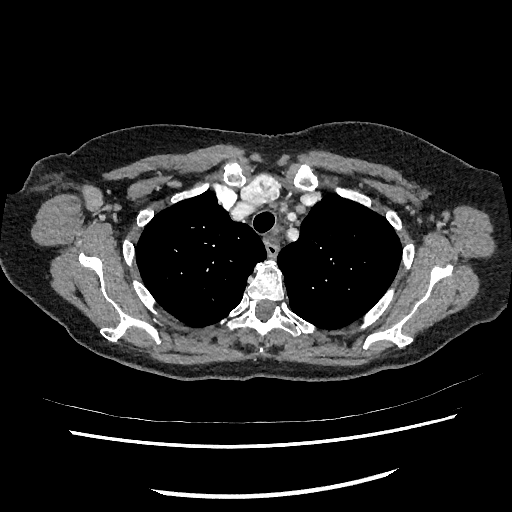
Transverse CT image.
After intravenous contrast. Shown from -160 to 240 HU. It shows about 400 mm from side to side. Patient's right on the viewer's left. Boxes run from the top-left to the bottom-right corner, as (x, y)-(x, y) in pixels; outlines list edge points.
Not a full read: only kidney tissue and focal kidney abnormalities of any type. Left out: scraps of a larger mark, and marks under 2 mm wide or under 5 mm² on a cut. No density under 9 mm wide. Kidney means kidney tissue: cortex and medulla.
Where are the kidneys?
This slice is roughly 20 cm above the level of the kidneys and shows no kidney.
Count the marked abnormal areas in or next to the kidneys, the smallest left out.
None.